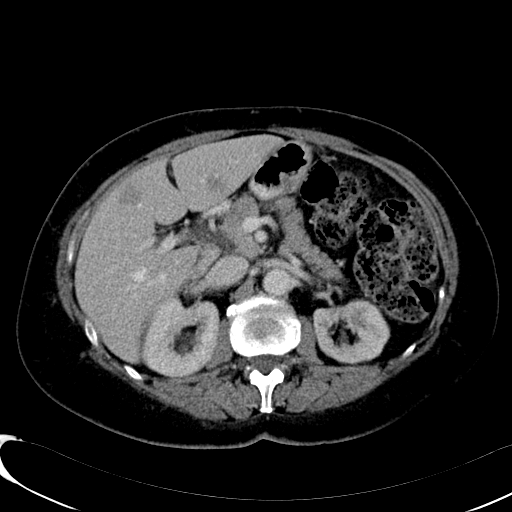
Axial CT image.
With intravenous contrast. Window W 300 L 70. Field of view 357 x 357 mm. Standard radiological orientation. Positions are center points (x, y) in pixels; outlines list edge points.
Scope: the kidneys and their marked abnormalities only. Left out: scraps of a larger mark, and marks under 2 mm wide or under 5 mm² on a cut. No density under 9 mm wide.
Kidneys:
Right kidney tissue: outline (176, 300) (179, 301) (179, 303) (185, 310) (196, 303) (211, 303) (216, 306) (218, 311) (218, 331) (216, 345) (211, 357) (201, 369) (195, 371) (194, 373) (182, 376) (164, 376) (163, 374) (156, 373) (155, 371) (149, 369) (146, 366) (145, 361) (143, 360) (143, 343) (145, 342) (146, 328) (148, 327) (148, 324) (151, 322) (153, 314) (162, 304) (167, 303) (168, 301), at the level of its upper pole. Left kidney tissue: outline (354, 300) (369, 301) (370, 303) (376, 305) (379, 308) (381, 315) (386, 320) (387, 325) (389, 326) (390, 336) (389, 340) (384, 345) (383, 350) (376, 359) (369, 361) (361, 361) (360, 363) (343, 363) (342, 361) (338, 361) (328, 356) (318, 346) (317, 332) (316, 328) (314, 327) (313, 316) (318, 308) (343, 307) (350, 301).
No focal abnormality is marked in either kidney on this image.